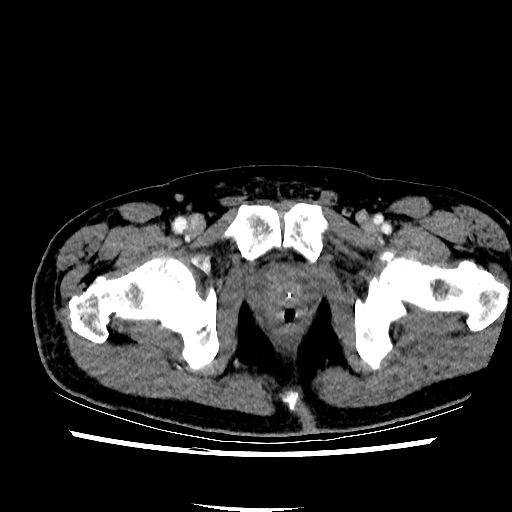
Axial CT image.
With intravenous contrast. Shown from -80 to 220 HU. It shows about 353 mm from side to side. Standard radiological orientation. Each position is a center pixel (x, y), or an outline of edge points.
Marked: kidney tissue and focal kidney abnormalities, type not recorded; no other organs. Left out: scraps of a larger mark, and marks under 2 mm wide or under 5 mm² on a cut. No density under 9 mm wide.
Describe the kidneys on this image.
This slice is roughly 20 cm below the level of the kidneys and shows no kidney.